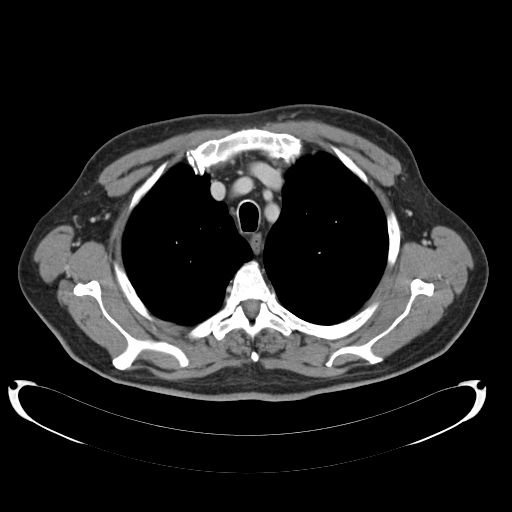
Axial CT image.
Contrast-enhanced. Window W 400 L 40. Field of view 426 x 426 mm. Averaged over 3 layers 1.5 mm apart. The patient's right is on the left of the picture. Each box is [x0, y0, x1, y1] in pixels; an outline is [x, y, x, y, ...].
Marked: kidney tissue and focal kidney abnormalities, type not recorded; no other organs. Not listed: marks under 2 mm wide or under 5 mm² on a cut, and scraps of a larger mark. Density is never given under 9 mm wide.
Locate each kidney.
No kidney is on this slice, which lies roughly 22 cm above the level of the kidneys.
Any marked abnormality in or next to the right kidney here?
No.
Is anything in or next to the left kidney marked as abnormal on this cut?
No.